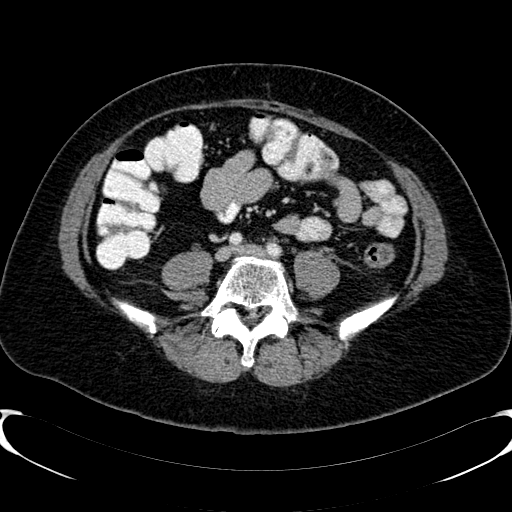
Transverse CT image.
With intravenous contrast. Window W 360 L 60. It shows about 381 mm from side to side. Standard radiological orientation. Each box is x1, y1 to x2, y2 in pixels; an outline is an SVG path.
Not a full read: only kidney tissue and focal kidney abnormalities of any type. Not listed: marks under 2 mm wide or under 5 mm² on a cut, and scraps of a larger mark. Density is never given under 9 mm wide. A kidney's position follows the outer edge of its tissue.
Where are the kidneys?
This slice is roughly 3 cm below the level of the kidneys and shows no kidney.
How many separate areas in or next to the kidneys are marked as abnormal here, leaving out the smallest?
None.